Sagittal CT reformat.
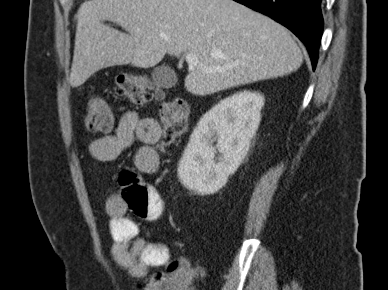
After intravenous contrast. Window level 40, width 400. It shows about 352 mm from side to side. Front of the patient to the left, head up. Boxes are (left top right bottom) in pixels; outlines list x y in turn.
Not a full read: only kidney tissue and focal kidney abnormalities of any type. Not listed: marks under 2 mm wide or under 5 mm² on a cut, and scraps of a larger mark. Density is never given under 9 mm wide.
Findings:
Right kidney tissue: (176 89 266 197).
No focal abnormality is marked in the right kidney on this image.